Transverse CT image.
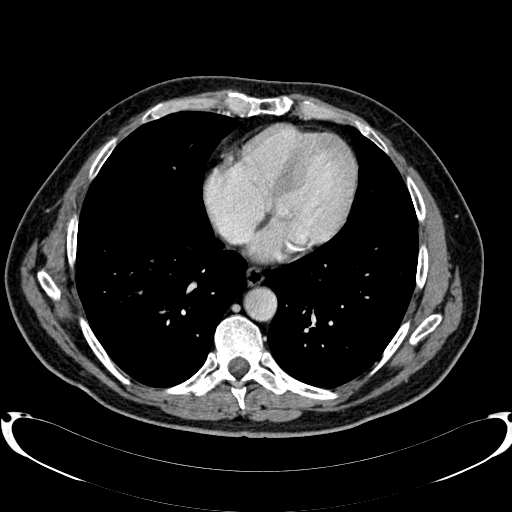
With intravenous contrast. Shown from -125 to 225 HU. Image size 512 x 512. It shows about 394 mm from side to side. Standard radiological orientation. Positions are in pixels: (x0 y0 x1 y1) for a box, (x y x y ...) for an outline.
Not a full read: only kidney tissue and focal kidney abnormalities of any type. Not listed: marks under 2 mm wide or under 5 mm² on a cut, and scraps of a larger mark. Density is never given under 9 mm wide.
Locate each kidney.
No kidney is on this slice, which lies about 9 cm above the level of the kidneys.
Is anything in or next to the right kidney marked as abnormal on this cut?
No.
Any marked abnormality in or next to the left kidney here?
No.